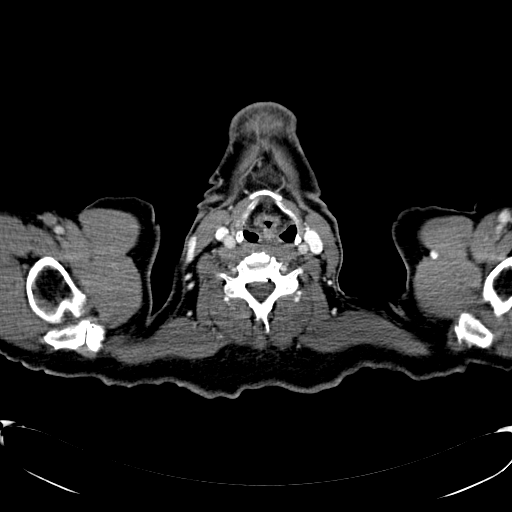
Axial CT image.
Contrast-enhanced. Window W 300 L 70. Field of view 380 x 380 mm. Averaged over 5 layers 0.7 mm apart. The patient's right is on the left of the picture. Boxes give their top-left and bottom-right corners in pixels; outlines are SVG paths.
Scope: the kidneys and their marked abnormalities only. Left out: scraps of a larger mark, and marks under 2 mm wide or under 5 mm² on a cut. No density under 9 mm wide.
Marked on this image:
The slice lies above the level of the kidney, by about 30 cm; no kidney tissue is cut.